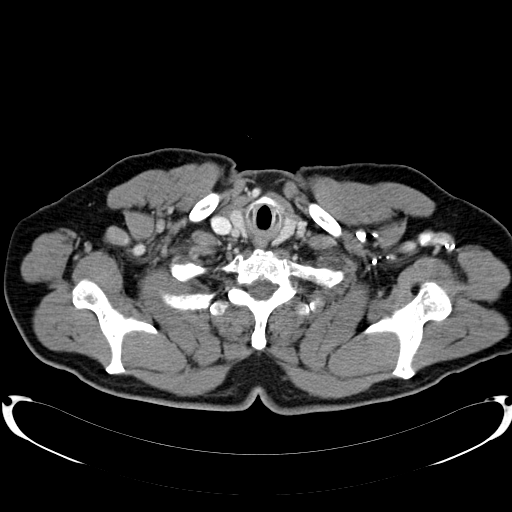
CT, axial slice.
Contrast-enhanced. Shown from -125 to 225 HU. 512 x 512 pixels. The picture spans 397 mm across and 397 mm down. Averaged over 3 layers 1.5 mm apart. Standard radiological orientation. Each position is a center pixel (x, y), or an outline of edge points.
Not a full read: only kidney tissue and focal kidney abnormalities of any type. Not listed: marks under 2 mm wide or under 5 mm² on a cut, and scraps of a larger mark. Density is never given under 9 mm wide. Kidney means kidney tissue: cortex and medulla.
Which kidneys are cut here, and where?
The slice lies above the level of the kidneys, by about 27 cm; no kidney tissue is cut.
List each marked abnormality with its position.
None.